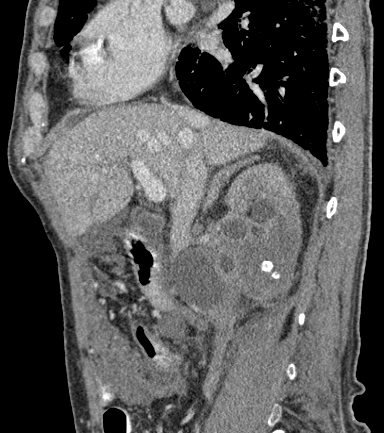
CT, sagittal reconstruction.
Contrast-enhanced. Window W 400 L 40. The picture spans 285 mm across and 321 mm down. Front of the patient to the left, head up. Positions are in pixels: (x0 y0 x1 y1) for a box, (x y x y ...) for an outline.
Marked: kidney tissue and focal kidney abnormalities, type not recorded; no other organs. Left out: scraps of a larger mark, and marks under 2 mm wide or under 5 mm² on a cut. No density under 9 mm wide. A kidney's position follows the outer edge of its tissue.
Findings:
Right kidney tissue: in two parts, (209 251 235 261) and outline (260 165 277 166 281 170 278 175 295 189 301 203 301 208 299 211 299 217 301 223 299 224 290 222 285 219 279 219 276 223 267 226 264 231 256 231 249 233 244 238 240 239 251 227 254 226 259 219 275 216 278 212 278 211 270 204 258 202 251 205 250 212 245 213 242 216 230 216 234 212 234 211 228 208 227 203 232 186 241 174).
72 mm focal lesion of the right kidney, outline (278 219 287 219 292 222 301 224 301 232 295 245 295 246 298 248 296 256 297 264 292 273 293 283 287 293 277 294 276 296 249 296 245 293 231 292 227 282 218 274 218 271 229 269 231 267 230 262 233 257 218 247 232 240 240 239 248 233 254 231 263 231 267 225 274 223); average density 40 HU, close to the kidney tissue beside it (about 35 HU), partly over 300 HU.